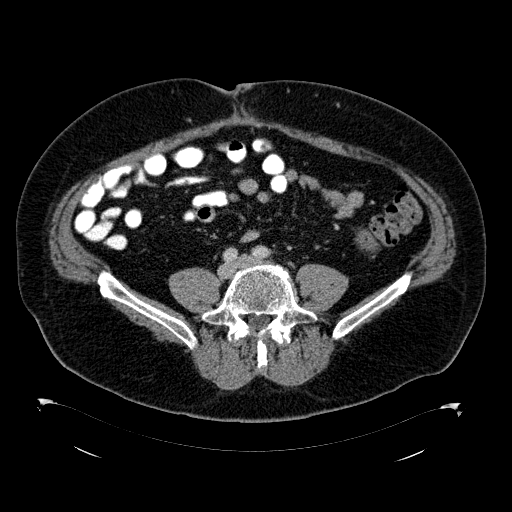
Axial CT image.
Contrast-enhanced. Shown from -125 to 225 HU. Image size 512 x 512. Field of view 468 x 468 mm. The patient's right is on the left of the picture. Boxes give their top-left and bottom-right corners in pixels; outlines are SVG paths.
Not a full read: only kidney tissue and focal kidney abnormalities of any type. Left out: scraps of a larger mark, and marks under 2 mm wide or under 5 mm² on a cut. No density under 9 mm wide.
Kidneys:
This slice is about 6 cm below the level of the kidneys and shows no kidney.